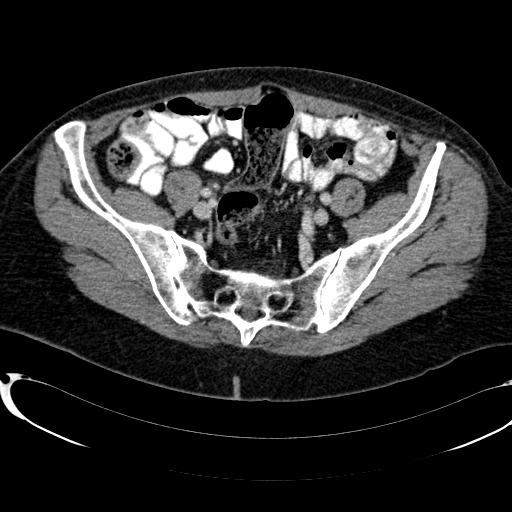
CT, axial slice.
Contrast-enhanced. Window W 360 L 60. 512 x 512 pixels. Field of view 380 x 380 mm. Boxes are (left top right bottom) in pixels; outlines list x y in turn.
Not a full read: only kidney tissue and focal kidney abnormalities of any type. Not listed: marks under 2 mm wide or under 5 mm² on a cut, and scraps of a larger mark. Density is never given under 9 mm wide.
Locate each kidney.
The slice lies below the level of the kidneys, by about 5 cm; no kidney tissue is cut.
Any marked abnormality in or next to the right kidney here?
No.
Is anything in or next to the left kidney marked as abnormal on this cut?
No.